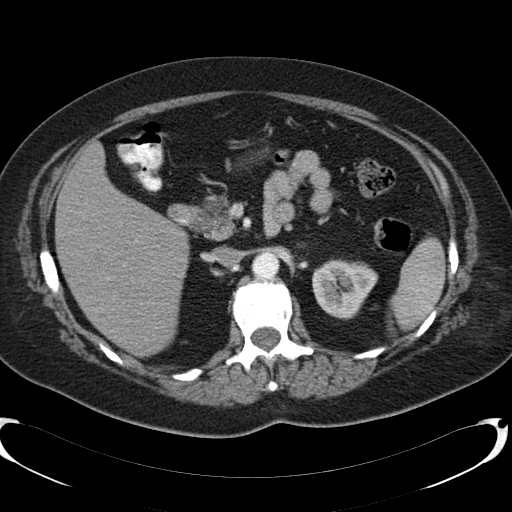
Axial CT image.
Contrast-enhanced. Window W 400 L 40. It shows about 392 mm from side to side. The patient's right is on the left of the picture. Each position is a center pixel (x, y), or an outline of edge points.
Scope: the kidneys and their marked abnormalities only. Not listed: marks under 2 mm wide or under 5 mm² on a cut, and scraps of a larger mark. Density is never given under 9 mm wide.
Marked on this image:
This cut lies at the very end of the right kidney. Left kidney tissue: outline (332, 260) (345, 260) (361, 264) (373, 270) (377, 274) (376, 285) (365, 298) (358, 312) (349, 319) (338, 319) (325, 312) (321, 307) (313, 290) (314, 273) (319, 267); the slice crosses its upper pole.
No abnormality is recorded in the left kidney on this cut.